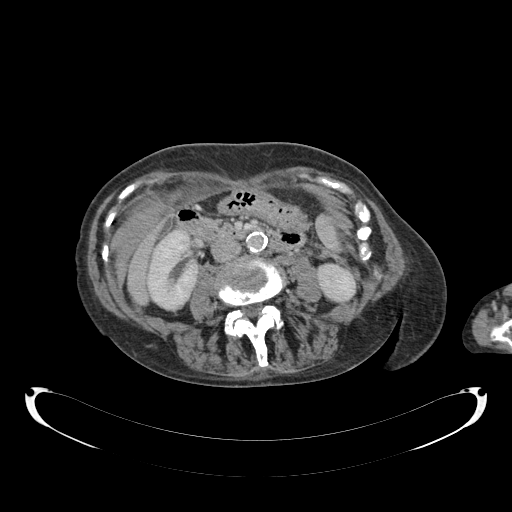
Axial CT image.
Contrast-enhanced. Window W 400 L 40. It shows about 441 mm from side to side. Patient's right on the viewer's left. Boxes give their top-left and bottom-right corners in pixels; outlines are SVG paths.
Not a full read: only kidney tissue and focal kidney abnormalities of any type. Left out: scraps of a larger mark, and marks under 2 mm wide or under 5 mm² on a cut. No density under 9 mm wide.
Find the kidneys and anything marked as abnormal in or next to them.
Right kidney x1=145 y1=228 x2=200 y2=313. Left kidney tissue: x1=316 y1=261 x2=359 y2=304, cut through its lower pole.
No focal abnormality is marked in either kidney on this image.